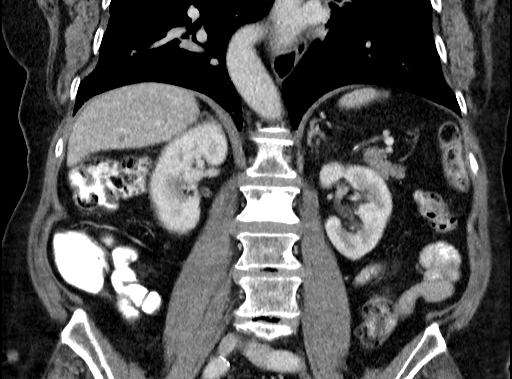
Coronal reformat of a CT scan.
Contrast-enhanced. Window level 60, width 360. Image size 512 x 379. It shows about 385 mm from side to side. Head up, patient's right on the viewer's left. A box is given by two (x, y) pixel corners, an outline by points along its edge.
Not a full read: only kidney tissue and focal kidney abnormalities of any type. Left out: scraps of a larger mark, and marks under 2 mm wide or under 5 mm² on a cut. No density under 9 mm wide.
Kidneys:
Right kidney (148, 118)-(229, 236). Left kidney tissue: (318, 161)-(394, 262).
No abnormality is recorded in either kidney on this cut.